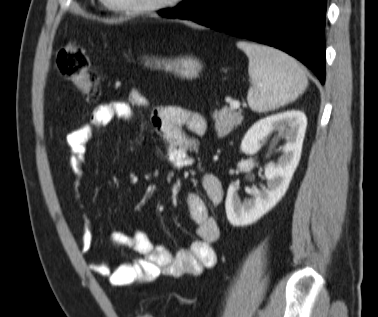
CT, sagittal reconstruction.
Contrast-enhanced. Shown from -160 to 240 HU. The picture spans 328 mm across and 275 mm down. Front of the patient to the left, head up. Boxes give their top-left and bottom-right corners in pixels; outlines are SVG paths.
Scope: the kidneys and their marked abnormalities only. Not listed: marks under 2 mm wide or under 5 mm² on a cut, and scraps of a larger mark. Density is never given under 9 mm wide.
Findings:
Left kidney tissue: x1=223 y1=108 x2=309 y2=229.
The left kidney shows no marked focal abnormality here.